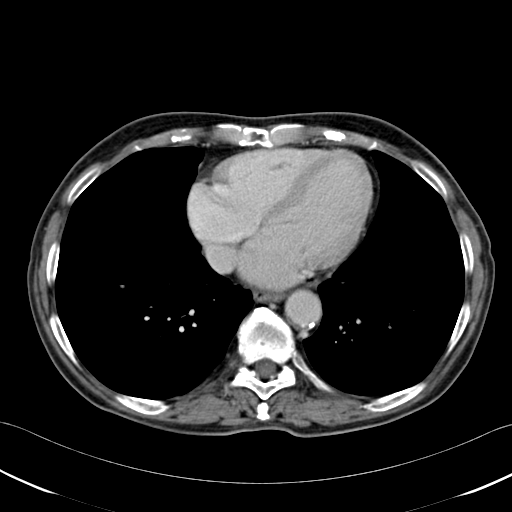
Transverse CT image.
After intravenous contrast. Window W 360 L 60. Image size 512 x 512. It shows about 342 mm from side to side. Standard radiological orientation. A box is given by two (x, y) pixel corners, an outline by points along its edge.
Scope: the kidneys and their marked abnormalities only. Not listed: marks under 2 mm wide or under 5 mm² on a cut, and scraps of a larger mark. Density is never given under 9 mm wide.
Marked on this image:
This slice is about 8 cm above the level of the kidneys and shows no kidney.